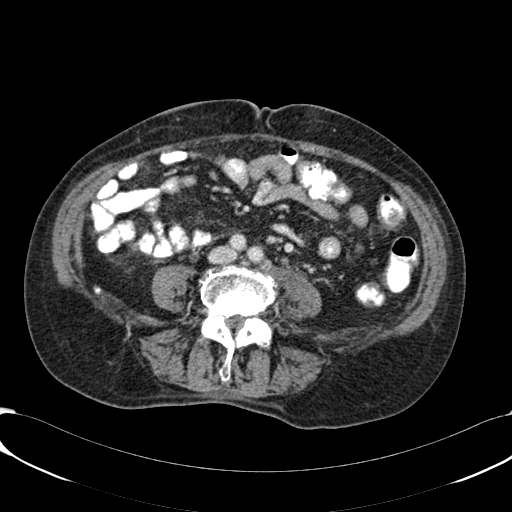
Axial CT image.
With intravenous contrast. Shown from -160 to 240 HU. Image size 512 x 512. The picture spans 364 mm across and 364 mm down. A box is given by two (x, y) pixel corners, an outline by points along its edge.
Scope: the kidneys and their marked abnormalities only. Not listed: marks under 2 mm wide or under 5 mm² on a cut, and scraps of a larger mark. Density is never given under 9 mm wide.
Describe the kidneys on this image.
No kidney is on this slice, which lies less than 3 cm below the level of the kidneys.